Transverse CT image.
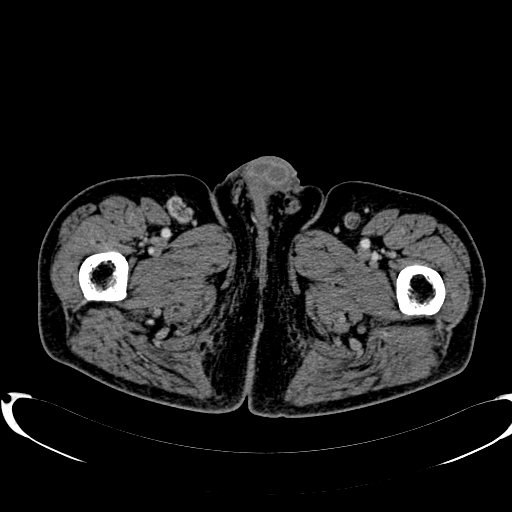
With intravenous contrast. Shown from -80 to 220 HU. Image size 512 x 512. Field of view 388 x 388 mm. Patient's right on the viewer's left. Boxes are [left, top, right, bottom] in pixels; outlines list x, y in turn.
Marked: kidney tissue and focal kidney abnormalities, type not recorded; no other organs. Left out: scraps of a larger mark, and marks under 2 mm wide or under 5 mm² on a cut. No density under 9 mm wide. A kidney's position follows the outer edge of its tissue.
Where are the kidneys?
This slice is roughly 24 cm below the level of the kidneys and shows no kidney.
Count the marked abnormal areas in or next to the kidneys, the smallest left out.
None.